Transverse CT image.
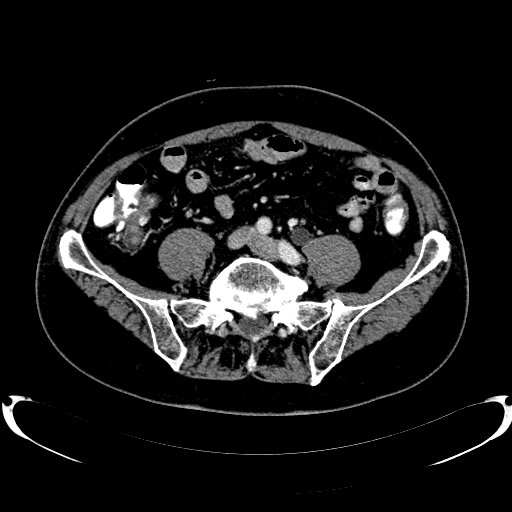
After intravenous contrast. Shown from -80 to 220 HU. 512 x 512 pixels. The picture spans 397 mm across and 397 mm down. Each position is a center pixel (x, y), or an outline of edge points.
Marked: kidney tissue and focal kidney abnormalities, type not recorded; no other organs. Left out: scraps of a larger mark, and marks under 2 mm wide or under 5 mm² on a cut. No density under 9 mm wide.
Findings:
The slice lies below the level of the kidneys, by roughly 4 cm; no kidney tissue is cut.